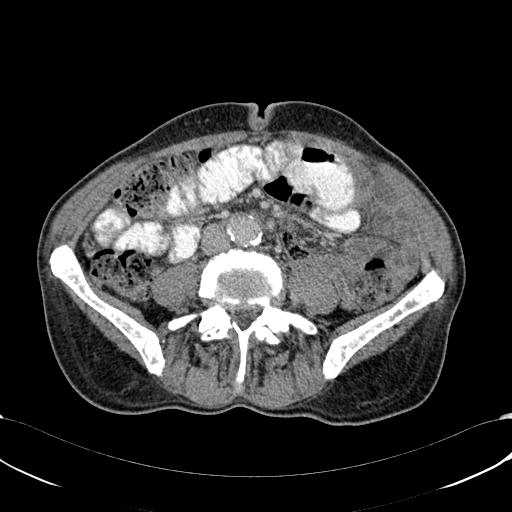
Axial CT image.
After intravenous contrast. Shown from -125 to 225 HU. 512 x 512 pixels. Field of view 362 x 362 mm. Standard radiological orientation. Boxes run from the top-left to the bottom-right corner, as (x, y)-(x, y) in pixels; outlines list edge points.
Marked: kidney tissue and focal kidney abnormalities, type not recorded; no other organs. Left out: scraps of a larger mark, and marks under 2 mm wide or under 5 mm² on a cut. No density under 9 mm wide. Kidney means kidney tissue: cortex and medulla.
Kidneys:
This slice is less than 3 cm below the level of the kidneys and shows no kidney.